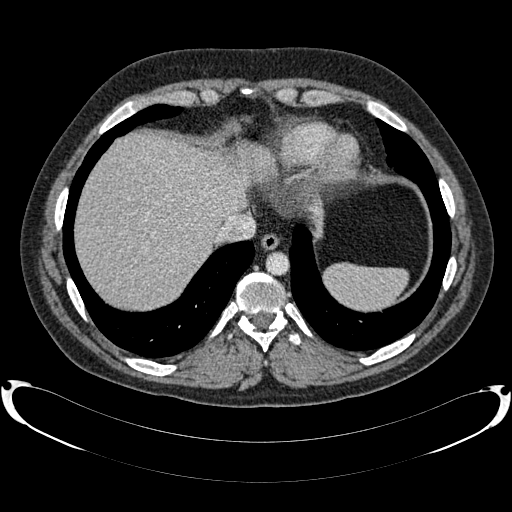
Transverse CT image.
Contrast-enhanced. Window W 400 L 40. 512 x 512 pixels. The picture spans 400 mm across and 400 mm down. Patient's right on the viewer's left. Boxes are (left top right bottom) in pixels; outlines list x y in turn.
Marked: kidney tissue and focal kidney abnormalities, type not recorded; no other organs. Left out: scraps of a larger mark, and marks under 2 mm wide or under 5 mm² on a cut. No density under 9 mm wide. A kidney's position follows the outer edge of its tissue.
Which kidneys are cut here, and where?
No kidney is on this slice, which lies roughly 7 cm above the level of the kidneys.
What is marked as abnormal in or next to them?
None.